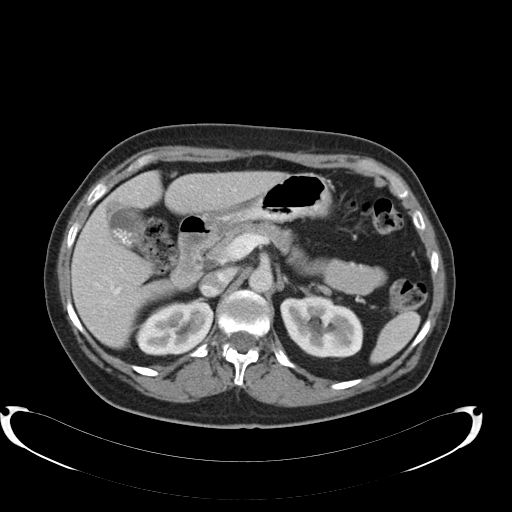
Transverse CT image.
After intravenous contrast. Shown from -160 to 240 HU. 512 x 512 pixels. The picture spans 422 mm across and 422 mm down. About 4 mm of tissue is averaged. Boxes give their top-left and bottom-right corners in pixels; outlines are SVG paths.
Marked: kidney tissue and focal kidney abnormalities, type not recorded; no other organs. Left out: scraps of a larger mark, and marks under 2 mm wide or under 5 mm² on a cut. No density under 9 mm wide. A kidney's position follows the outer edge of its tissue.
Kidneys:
Right kidney x1=136 y1=299 x2=216 y2=357. The left renal parenchyma is at x1=278 y1=295 x2=365 y2=359, cut through its upper pole.
No focal abnormality is marked in either kidney on this image.